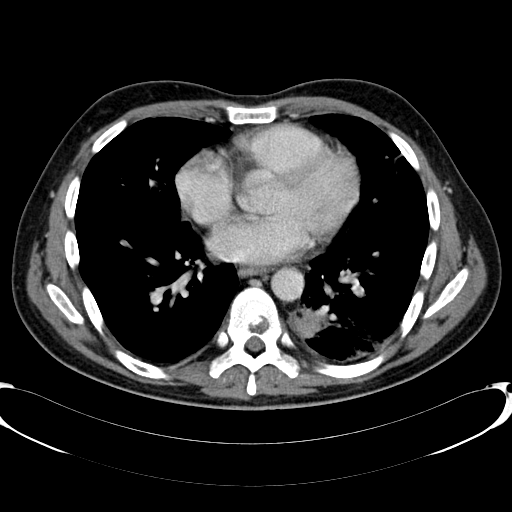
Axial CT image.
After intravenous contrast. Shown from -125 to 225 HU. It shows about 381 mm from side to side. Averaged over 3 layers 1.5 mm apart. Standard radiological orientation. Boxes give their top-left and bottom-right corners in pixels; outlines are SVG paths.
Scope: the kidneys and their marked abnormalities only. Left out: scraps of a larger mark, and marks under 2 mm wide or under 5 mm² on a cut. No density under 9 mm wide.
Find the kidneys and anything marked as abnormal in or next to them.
This slice is roughly 9 cm above the level of the kidneys and shows no kidney.